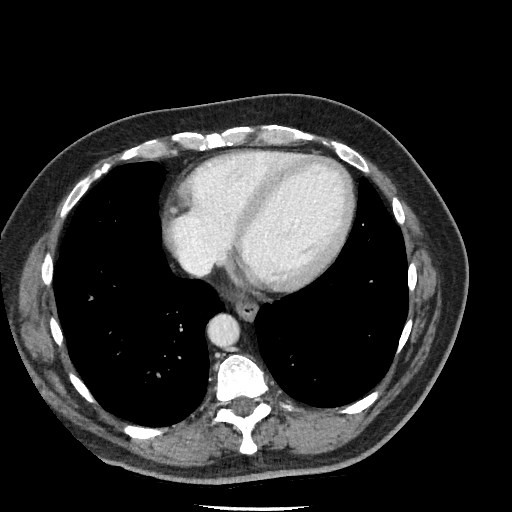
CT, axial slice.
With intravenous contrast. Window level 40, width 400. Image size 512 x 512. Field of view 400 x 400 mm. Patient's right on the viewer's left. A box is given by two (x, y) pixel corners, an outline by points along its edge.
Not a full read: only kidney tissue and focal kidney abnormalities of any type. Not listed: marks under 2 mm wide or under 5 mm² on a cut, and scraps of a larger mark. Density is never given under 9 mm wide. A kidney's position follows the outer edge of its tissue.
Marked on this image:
The slice lies above the level of the kidney, by about 5 cm; no kidney tissue is cut.